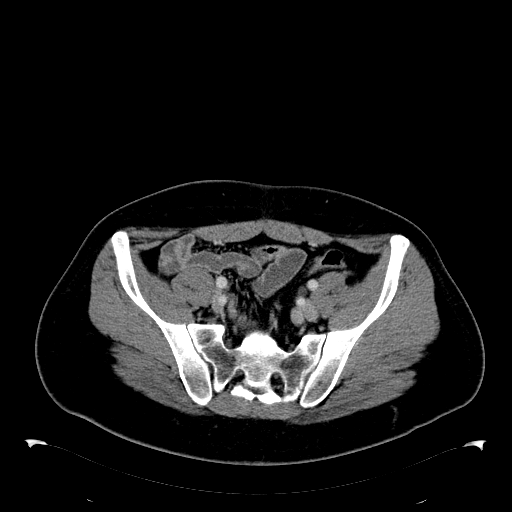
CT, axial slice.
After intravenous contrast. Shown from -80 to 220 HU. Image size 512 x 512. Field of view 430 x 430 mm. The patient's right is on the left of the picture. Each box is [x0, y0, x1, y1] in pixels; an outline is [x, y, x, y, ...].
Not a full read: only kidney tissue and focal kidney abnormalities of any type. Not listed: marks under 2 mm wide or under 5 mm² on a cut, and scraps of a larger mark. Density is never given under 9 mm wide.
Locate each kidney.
This slice is roughly 12 cm below the level of the kidneys and shows no kidney.
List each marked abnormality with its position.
None.